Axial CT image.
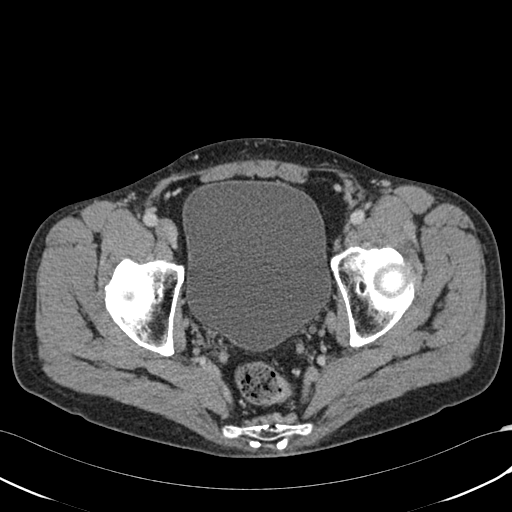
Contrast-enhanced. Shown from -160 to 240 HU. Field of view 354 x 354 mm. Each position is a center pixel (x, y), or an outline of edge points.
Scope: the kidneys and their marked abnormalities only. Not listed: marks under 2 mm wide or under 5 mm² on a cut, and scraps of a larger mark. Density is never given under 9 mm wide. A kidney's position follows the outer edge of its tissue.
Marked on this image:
This slice is about 15 cm below the level of the kidneys and shows no kidney.